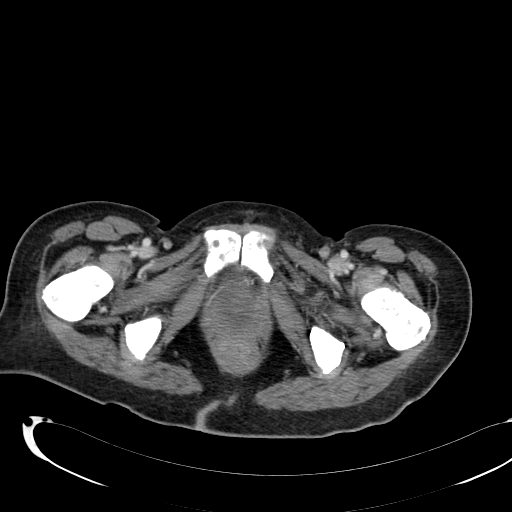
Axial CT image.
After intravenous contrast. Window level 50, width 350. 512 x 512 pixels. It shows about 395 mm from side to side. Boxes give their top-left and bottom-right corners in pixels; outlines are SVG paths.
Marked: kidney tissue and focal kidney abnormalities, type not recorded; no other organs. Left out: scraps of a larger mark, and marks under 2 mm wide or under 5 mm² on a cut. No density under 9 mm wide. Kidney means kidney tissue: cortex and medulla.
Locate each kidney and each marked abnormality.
This slice is about 17 cm below the level of the kidneys and shows no kidney.